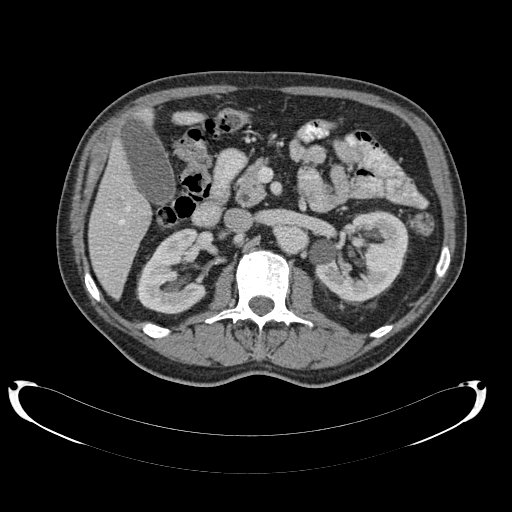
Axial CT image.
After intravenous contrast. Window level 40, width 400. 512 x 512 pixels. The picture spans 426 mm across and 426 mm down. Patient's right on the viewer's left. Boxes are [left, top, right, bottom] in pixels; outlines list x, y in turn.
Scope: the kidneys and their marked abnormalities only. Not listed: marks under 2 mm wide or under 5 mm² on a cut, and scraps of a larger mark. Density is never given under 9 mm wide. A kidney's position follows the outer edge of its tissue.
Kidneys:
Right kidney tissue: [135, 227, 207, 316], cut through its middle third. Left kidney tissue: outline [377, 211, 383, 211, 393, 215, 404, 226, 407, 233, 407, 247, 405, 256, 396, 277, 392, 283, 382, 292, 368, 300, 345, 300, 330, 290, 320, 279, 316, 266, 327, 265, 335, 262, 341, 273, 347, 279, 351, 281, 355, 281, 363, 277, 367, 270, 369, 247, 371, 245, 382, 242, 383, 237, 376, 230, 356, 229, 353, 225, 353, 219, 362, 213, 371, 213].
The left kidney has a focal lesion of 25 x 24 mm, medial part, at [306, 237, 338, 267]; average density 15 HU, close to water in density.
The right kidney shows no marked focal lesion here.